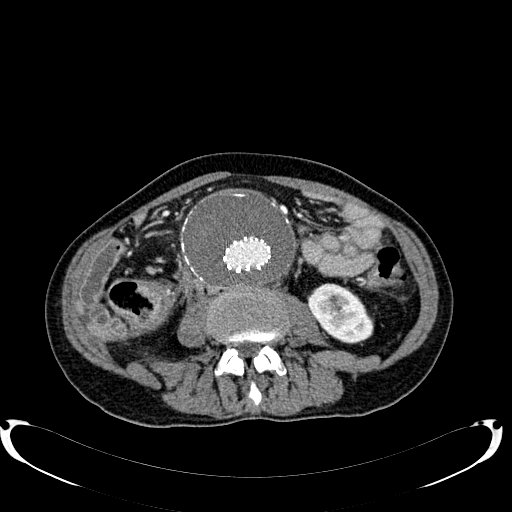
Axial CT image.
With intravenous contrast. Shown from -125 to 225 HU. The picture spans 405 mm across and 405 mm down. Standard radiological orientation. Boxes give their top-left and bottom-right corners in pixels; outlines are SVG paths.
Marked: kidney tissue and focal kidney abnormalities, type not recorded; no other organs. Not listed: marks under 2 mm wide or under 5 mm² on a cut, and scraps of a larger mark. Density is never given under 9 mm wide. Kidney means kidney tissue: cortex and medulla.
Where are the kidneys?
The right kidney is not seen on this cut. Left kidney tissue: outline M322 284H336L337 286L346 288L362 301L365 309L367 310V313L370 317H372L374 321L373 334L370 338L360 341L359 343H344L343 341L334 338L324 330L319 321L316 319L314 313L311 311L310 306L308 305V298L310 297L312 292Z, cut through its lower pole.
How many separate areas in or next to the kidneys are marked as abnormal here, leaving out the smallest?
One.
12 x 6 mm lesion of the left kidney, anteromedial part, at x1=329 y1=295 x2=341 y2=311.